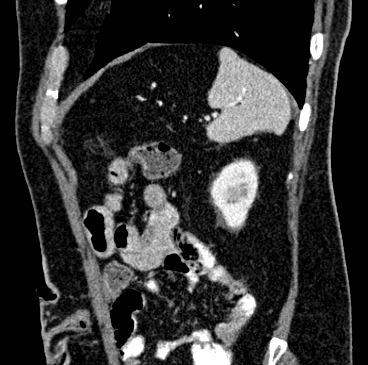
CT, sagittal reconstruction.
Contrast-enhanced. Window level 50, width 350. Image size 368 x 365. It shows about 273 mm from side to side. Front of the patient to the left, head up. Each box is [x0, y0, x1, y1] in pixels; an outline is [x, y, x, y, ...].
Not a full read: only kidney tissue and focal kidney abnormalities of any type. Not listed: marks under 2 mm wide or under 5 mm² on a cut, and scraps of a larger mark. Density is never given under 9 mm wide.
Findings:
Left kidney [209, 159, 260, 231].
The left kidney shows no marked lesion here.